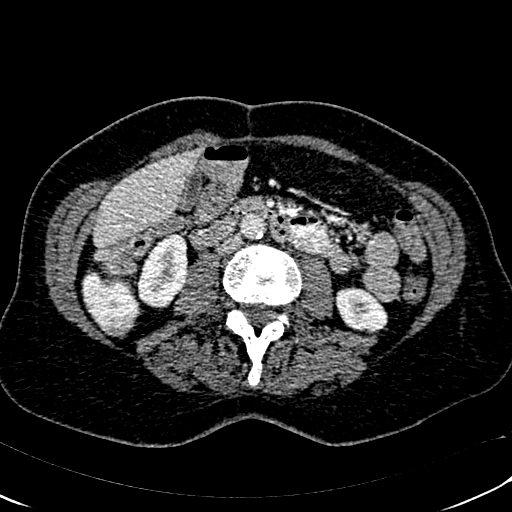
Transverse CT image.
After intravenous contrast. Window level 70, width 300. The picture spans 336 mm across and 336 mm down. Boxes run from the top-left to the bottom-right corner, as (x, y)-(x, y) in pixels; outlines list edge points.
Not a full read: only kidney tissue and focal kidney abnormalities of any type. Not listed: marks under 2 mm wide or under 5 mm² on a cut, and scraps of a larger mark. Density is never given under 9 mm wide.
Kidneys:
Right kidney tissue: outline (174, 235) (182, 236) (187, 247) (188, 270) (186, 281) (182, 291) (165, 308) (156, 310) (145, 303) (141, 295) (139, 297) (139, 276) (140, 278) (146, 261) (154, 248) (168, 236), cut through its lower pole. Left kidney tissue: outline (348, 288) (354, 288) (367, 293) (380, 304) (386, 313) (387, 317) (387, 323) (383, 328) (375, 330) (355, 330) (346, 323) (337, 305) (336, 297) (340, 290), cut through its lower pole.
No focal abnormality is marked in either kidney on this image.